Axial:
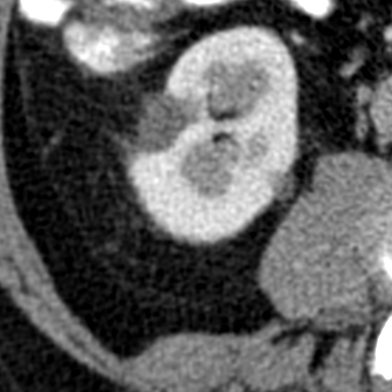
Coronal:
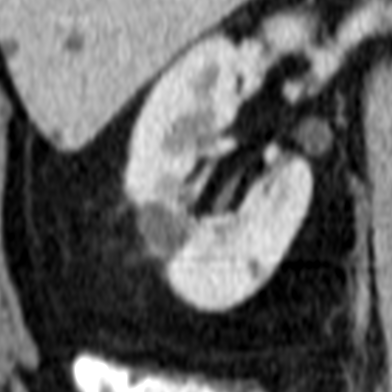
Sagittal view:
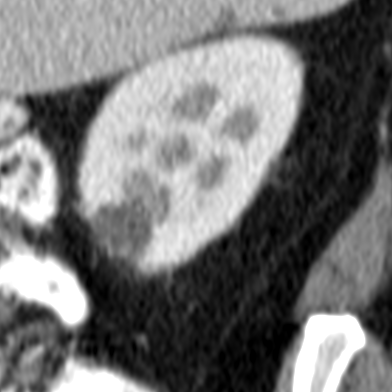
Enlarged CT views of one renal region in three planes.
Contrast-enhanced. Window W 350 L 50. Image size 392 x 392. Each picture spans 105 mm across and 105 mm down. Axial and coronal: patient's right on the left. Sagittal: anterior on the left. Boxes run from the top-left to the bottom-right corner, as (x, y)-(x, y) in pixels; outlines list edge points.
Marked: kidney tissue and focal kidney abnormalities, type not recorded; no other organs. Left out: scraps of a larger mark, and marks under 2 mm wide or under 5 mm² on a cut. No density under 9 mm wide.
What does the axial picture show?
Right kidney tissue: outline (238, 26) (265, 29) (281, 40) (288, 52) (294, 57) (296, 80) (299, 86) (296, 99) (296, 158) (291, 166) (293, 172) (290, 175) (275, 173) (268, 181) (269, 186) (280, 195) (279, 201) (267, 204) (257, 219) (245, 229) (239, 229) (234, 237) (218, 240) (213, 246) (202, 246) (197, 240) (184, 240) (167, 234) (167, 231) (159, 226) (151, 215) (147, 214) (141, 201) (141, 194) (136, 192) (133, 186) (133, 178) (130, 174) (130, 148) (133, 143) (138, 143) (143, 150) (162, 150) (181, 134) (189, 120) (189, 109) (171, 97) (162, 95) (167, 86) (167, 78) (172, 72) (173, 66) (180, 62) (181, 55) (188, 51) (193, 43) (199, 43) (215, 32) (235, 29), at the level of its lower third.
- 17 x 14 mm lesion of the right kidney, lateral part, at (137, 92)-(191, 152); attenuation near 25 HU, lower than the kidney tissue beside it (about 145 HU).
- 7 x 7 mm lesion of the right kidney, posteromedial part, at (266, 171)-(296, 197).
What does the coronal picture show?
Right kidney tissue: in two parts, outline (219, 33) (248, 48) (236, 80) (237, 106) (235, 114) (225, 132) (217, 139) (206, 143) (204, 154) (198, 159) (192, 174) (192, 181) (187, 187) (186, 197) (193, 219) (200, 223) (208, 223) (224, 213) (238, 212) (259, 180) (283, 161) (292, 157) (302, 157) (307, 163) (310, 175) (310, 193) (306, 213) (297, 226) (296, 234) (288, 243) (282, 261) (273, 270) (271, 277) (262, 278) (260, 288) (247, 301) (241, 302) (231, 312) (197, 312) (188, 302) (180, 298) (164, 275) (164, 264) (171, 260) (181, 247) (187, 237) (187, 232) (168, 207) (158, 203) (149, 203) (133, 208) (126, 198) (125, 175) (130, 163) (136, 121) (158, 80) (190, 46) and (261, 8)-(313, 53).
- 17 x 12 mm lesion of the right kidney, lateral lower third, at (135, 200)-(190, 264).
- Lesion of the right kidney, at (248, 260)-(264, 280); smaller than 5 mm in this plane.
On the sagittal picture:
Right kidney tissue: outline (238, 34) (245, 34) (252, 39) (267, 39) (287, 45) (300, 62) (302, 92) (297, 103) (293, 133) (275, 159) (258, 191) (237, 221) (231, 224) (225, 233) (216, 236) (210, 245) (202, 247) (196, 255) (174, 267) (139, 266) (135, 259) (147, 245) (150, 231) (148, 219) (157, 214) (151, 207) (142, 206) (135, 201) (128, 201) (118, 207) (104, 208) (98, 215) (96, 223) (93, 226) (88, 225) (83, 216) (82, 198) (78, 193) (78, 169) (82, 165) (85, 154) (86, 135) (110, 93) (120, 80) (131, 74) (134, 68) (160, 56) (177, 54) (193, 45) (216, 44).
The right kidney has a lesion of 18 x 16 mm, anterior lower third, at (92, 198)-(160, 264).
Axial (137, 92)-(191, 152), coronal (135, 200)-(190, 264) and sagittal (92, 198)-(160, 264) show the same lesion: right kidney, lateral lower third, 14 x 17 x 17 mm (transverse x AP x craniocaudal).